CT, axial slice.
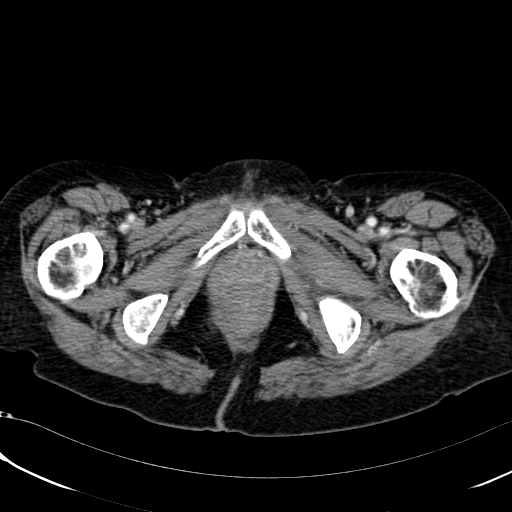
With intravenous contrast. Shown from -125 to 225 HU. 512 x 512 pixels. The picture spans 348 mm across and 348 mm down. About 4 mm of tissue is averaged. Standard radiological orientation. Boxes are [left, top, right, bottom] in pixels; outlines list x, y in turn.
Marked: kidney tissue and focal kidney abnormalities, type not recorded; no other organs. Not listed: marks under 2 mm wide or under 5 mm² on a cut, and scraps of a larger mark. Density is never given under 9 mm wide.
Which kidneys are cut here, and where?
The slice lies below the level of the kidneys, by about 19 cm; no kidney tissue is cut.
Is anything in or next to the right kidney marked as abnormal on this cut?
No.
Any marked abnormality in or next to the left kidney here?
No.